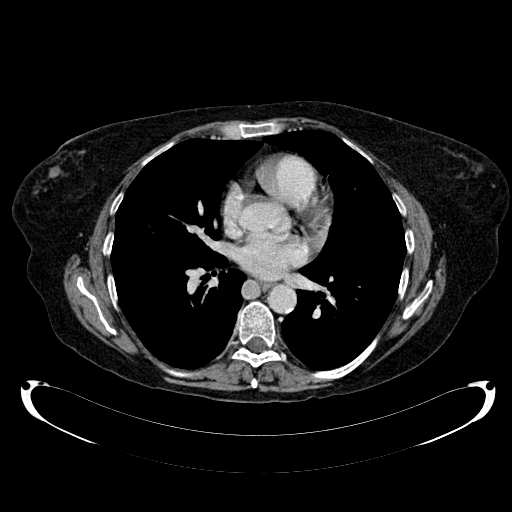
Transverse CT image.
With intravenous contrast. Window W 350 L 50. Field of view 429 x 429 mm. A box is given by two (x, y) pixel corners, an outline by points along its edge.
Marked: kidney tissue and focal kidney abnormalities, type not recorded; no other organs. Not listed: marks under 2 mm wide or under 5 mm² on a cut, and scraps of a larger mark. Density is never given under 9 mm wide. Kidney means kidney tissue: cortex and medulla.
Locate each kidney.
The slice lies above the level of the kidney, by about 11 cm; no kidney tissue is cut.
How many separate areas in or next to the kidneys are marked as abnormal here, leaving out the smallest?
None.